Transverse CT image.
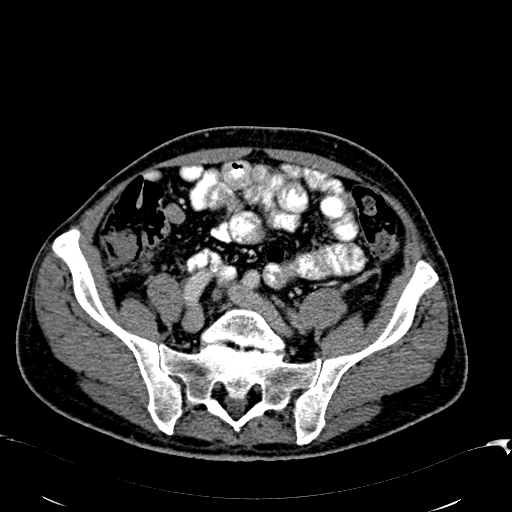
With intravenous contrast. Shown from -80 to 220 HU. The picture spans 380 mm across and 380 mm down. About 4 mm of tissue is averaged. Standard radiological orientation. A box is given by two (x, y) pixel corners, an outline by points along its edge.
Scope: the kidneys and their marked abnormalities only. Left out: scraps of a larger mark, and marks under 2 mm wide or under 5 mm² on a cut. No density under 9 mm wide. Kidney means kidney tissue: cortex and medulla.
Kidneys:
This slice is less than 3 cm below the level of the kidneys and shows no kidney.